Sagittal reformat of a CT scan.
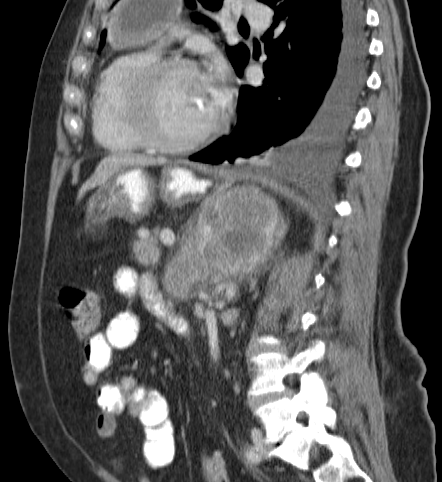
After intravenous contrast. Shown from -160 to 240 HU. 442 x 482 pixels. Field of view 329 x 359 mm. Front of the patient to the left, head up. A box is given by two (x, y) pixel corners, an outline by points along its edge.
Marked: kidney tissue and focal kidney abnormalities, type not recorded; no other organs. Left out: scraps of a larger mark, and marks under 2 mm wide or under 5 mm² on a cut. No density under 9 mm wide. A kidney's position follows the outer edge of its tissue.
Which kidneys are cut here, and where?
No left kidney tissue is outlined on this cut, only the mass.
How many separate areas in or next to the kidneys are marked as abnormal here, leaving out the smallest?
One.
Mass next to the left kidney, 103 x 61 mm, outline (238, 189) (256, 189) (261, 191) (270, 197) (279, 210) (274, 222) (268, 244) (259, 265) (250, 270) (238, 272) (235, 274) (216, 272) (210, 276) (207, 276) (199, 280) (192, 287) (191, 290) (184, 295) (178, 296) (169, 293) (167, 291) (165, 282) (168, 265) (171, 260) (187, 244) (188, 240) (192, 236) (191, 231) (201, 207) (213, 195); more likely adrenal than renal; about 60 HU inside.